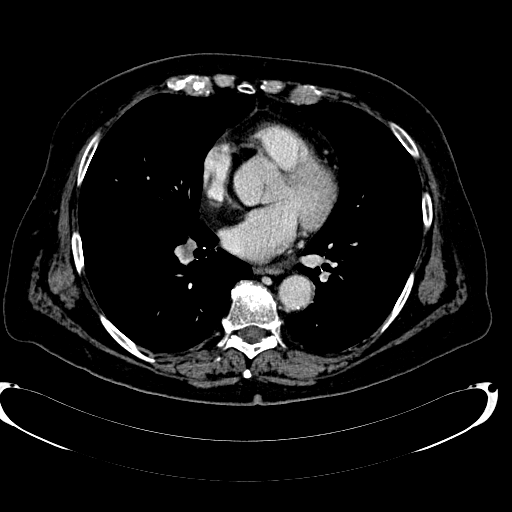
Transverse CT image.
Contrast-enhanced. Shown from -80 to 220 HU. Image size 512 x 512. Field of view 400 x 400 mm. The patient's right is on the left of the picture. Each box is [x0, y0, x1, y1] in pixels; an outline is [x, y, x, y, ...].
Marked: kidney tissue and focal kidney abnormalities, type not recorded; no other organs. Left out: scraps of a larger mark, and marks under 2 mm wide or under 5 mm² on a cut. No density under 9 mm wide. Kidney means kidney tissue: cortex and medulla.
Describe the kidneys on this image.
No kidney is on this slice, which lies roughly 12 cm above the level of the kidneys.